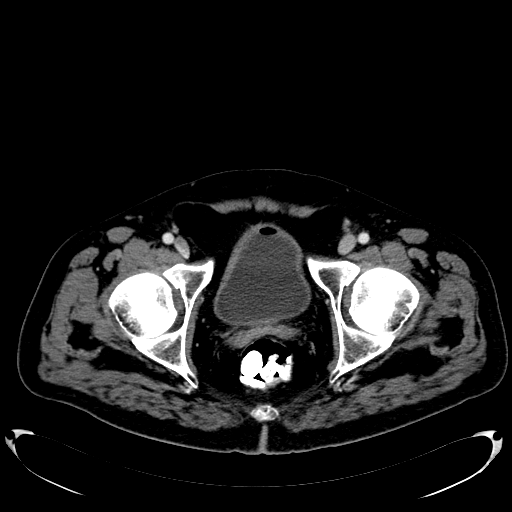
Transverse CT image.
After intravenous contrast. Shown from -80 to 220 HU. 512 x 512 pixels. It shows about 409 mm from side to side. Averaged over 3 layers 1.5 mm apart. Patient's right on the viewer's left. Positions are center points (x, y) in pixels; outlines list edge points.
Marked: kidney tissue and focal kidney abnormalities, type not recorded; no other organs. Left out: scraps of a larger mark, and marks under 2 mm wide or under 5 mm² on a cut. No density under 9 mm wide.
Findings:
No kidney is on this slice, which lies about 18 cm below the level of the kidneys.